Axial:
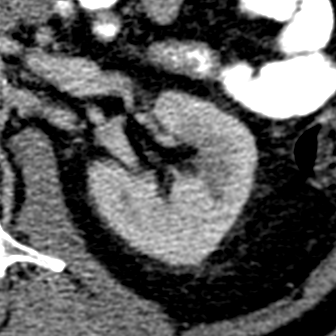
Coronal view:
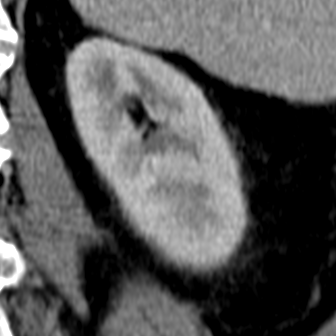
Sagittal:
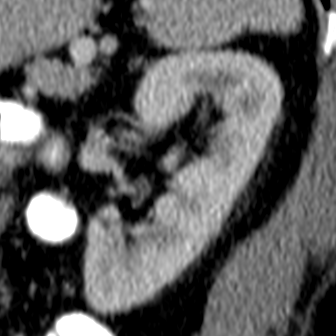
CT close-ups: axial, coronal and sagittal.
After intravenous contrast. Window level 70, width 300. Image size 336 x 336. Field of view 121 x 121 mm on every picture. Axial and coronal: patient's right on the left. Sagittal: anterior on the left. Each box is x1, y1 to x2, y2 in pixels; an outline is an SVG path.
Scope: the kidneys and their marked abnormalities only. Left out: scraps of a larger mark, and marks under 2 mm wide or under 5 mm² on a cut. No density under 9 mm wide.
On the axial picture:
Left kidney tissue: outline M160 94H179L195 100L207 102L221 112L243 123L251 133L256 146L253 183L251 191L241 207V211L237 215L233 225L220 245L210 255L196 262L174 264L162 260L127 241L124 237L110 228L100 209L96 205V197L90 189V173L94 166L101 162H114L116 164H120L129 171V175L132 178H134L136 175L145 181L155 183L158 187V194L161 197H165L181 177H190L204 166V160L198 152L179 143L161 125L158 124V118L154 107Z; the slice crosses its middle third.
No abnormality is recorded in the left kidney on this cut.
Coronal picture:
Left kidney tissue: outline M97 36L111 38L116 42L125 43L131 47H139L174 64L189 76L200 89L218 125L231 146L237 159L238 183L243 194V208L246 220L239 245L228 258L220 263L210 266H197L190 264L162 249L138 232L137 227L86 148L77 129L76 118L71 104V95L66 78L67 60L76 47L86 39Z.
The left kidney shows no marked abnormality here.
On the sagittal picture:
Left kidney tissue: outline M216 49L240 50L257 56L262 61L270 64L281 85L280 112L276 117L256 163L239 194L228 210L216 235L198 252L152 302L114 313L97 310L88 304L85 290V251L91 219L101 218L103 223L112 230H125L132 226L146 224L153 218L156 210V202L166 194L173 179L192 159L203 154L212 147L221 124V111L219 104L209 93H201L197 95L186 107L180 117L165 126H145L134 120V94L141 87L143 78L160 59H164L170 55H179L186 51H207Z.
No abnormality is recorded in the left kidney on this cut.